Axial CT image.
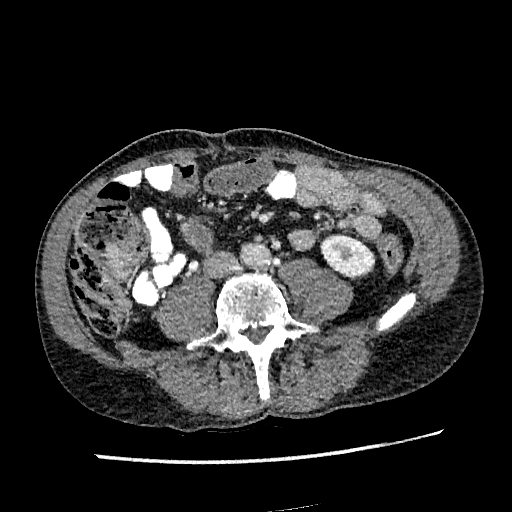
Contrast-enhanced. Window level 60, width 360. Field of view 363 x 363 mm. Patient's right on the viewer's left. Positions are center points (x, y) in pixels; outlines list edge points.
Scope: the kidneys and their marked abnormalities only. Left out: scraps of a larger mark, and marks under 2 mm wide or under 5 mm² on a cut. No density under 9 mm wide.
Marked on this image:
The right kidney is not seen on this cut. Left kidney tissue: outline (331, 236) (351, 237) (355, 240) (360, 241) (366, 247) (370, 248) (375, 257) (375, 264) (371, 271) (368, 274) (351, 278) (350, 276) (340, 274) (338, 271) (330, 267) (329, 263) (324, 258) (322, 252) (322, 243) (326, 238); the slice crosses its lower pole.
The left kidney shows no marked lesion here.